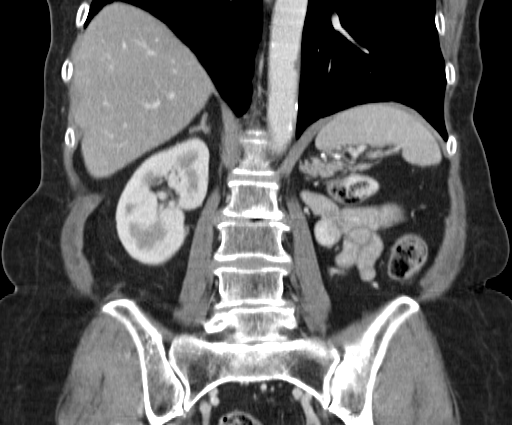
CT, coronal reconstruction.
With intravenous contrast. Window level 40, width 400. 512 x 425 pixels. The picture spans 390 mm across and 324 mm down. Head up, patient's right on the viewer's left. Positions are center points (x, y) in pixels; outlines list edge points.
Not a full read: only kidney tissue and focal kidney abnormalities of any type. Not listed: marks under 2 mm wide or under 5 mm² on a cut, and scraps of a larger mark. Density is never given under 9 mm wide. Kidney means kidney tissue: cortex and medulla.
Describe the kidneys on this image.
Right kidney tissue: outline (189, 140) (199, 140) (203, 142) (208, 149) (209, 176) (205, 198) (200, 207) (198, 207) (195, 210) (186, 210) (184, 212) (184, 238) (181, 246) (172, 257) (160, 265) (144, 264) (139, 262) (129, 254) (129, 252) (123, 246) (119, 238) (116, 226) (116, 209) (118, 206) (119, 199) (127, 183) (143, 162) (155, 154) (168, 150) (182, 142). The left kidney is absent.
No focal abnormality is marked in the right kidney on this image.